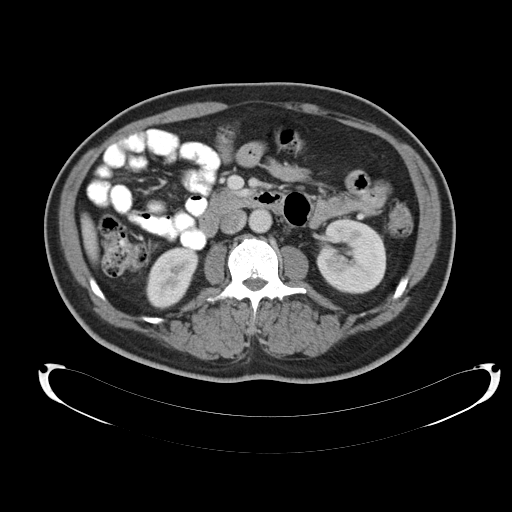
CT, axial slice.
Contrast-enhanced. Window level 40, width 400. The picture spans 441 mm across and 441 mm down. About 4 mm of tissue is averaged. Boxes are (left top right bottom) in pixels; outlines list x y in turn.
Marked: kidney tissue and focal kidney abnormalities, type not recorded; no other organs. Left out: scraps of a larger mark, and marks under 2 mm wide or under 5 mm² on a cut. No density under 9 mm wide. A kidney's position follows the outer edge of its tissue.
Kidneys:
Right kidney tissue: (145 246 199 310); the slice crosses its lower pole. The left renal parenchyma is at (315 217 388 295), cut through its interpolar region.
No focal abnormality is marked in either kidney on this image.